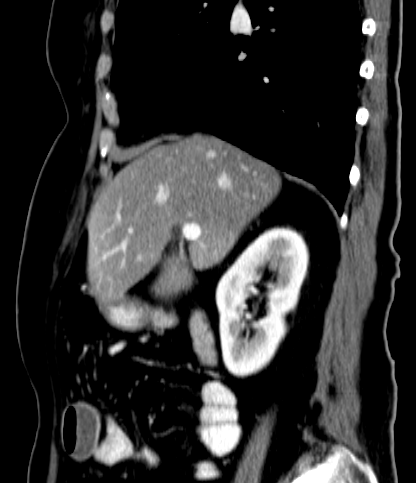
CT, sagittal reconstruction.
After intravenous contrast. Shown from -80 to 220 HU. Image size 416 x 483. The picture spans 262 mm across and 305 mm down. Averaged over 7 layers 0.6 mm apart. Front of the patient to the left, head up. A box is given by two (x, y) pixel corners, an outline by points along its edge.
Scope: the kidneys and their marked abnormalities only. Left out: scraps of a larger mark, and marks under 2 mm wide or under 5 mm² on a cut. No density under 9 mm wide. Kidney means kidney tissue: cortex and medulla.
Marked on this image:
The right renal parenchyma is at (214, 224)-(309, 378).
No focal lesion is recorded in the right kidney on this cut.